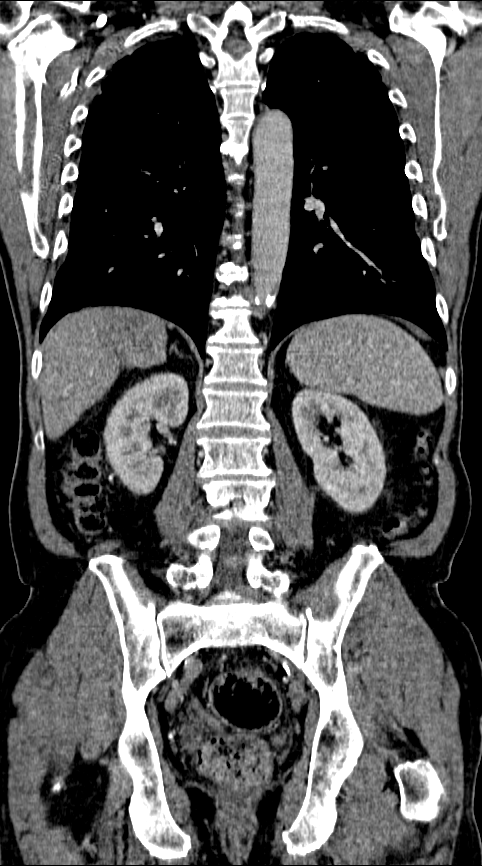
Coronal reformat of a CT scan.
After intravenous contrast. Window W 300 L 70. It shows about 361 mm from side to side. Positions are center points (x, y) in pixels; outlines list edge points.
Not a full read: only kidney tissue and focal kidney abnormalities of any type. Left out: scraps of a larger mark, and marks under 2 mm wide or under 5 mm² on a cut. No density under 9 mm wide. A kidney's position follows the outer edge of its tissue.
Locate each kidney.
Right kidney tissue: outline (159, 373) (175, 373) (177, 375) (180, 375) (184, 382) (186, 383) (189, 393) (187, 417) (180, 427) (158, 425) (151, 418) (142, 425) (150, 436) (151, 445) (149, 454) (156, 455) (162, 459) (163, 473) (160, 476) (159, 483) (155, 489) (149, 491) (145, 495) (136, 495) (119, 479) (107, 455) (106, 440) (104, 433) (107, 428) (110, 412) (113, 410) (120, 397) (135, 383) (138, 383) (139, 381) (144, 381) (153, 375) (157, 375). Left kidney tissue: outline (304, 389) (316, 389) (318, 391) (323, 391) (325, 393) (332, 393) (334, 395) (345, 397) (355, 403) (366, 415) (382, 445) (386, 471) (384, 485) (378, 496) (376, 503) (364, 513) (354, 513) (349, 509) (346, 509) (333, 499) (319, 485) (319, 482) (315, 475) (314, 462) (308, 455) (306, 455) (301, 445) (292, 419) (293, 401) (297, 393).
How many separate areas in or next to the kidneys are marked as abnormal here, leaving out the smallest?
None.
No focal abnormality is marked in either kidney on this image.